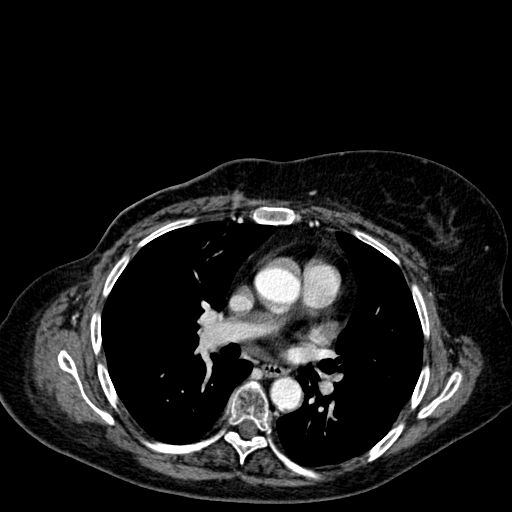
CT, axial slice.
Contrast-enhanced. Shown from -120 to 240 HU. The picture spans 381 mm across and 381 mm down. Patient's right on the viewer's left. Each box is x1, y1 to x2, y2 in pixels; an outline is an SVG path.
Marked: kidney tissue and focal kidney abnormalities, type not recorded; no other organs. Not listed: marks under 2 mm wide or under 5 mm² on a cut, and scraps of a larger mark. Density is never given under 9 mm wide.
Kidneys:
The slice lies above the level of the kidneys, by roughly 11 cm; no kidney tissue is cut.